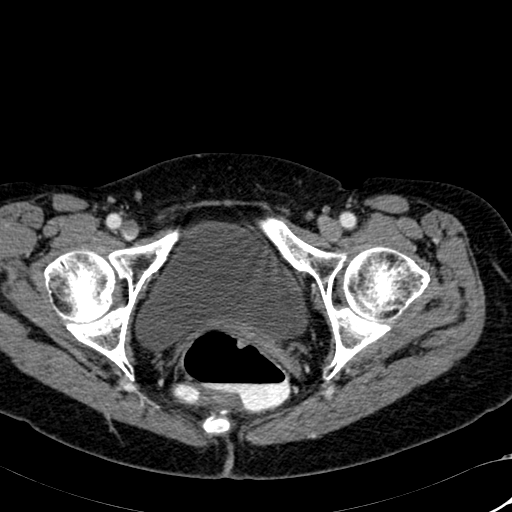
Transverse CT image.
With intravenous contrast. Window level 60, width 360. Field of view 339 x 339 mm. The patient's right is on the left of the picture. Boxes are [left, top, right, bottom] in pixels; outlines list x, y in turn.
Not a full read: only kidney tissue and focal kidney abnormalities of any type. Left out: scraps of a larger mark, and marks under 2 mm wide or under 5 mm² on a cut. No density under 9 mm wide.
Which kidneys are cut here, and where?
No kidney is on this slice, which lies roughly 17 cm below the level of the kidney.
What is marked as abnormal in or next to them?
None.